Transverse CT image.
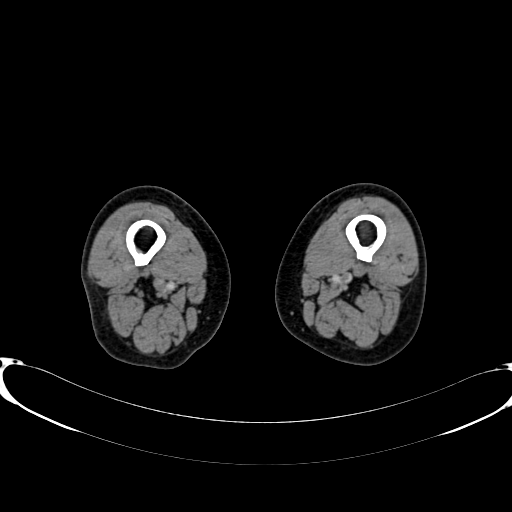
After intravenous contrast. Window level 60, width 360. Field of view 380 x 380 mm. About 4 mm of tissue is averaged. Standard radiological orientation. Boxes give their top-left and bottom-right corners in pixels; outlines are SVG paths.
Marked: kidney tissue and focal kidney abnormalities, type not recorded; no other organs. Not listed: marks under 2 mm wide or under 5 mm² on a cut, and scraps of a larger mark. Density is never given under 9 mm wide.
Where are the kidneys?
No kidney is on this slice, which lies about 42 cm below the level of the kidneys.
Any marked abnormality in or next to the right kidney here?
No.
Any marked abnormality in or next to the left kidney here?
No.